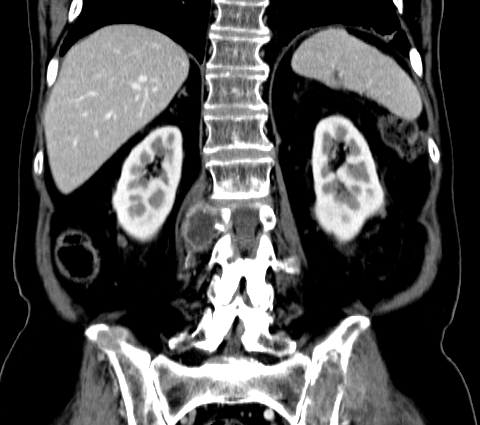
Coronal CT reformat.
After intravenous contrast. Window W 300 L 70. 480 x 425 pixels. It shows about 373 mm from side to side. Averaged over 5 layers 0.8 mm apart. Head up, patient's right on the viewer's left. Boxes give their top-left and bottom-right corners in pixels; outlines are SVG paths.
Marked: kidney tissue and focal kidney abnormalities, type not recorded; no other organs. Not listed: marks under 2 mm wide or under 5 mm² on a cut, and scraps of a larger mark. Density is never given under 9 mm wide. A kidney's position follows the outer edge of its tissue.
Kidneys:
Right kidney x1=110 y1=123 x2=185 y2=243. Left kidney tissue: outline M334 115H341L351 120L365 138L374 158L380 185L384 190L383 203L365 221L359 233L347 241L338 240L325 230L319 223L318 217L315 212L316 195L312 168L314 132L318 122L322 118Z.
8 x 8 mm abnormality of the right kidney, lower pole, at x1=116 y1=236 x2=127 y2=248. Left renal abnormality, at x1=311 y1=210 x2=319 y2=221; seen only at its margin on this cut. The left kidney has an abnormality of 10 x 8 mm, lateral part, at x1=375 y1=204 x2=388 y2=219.
Summary: three marked abnormalities.